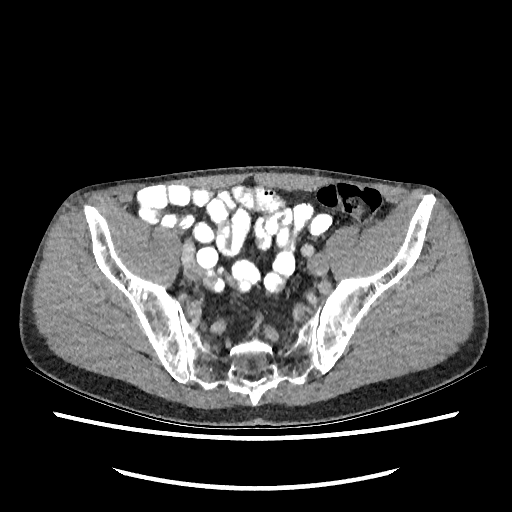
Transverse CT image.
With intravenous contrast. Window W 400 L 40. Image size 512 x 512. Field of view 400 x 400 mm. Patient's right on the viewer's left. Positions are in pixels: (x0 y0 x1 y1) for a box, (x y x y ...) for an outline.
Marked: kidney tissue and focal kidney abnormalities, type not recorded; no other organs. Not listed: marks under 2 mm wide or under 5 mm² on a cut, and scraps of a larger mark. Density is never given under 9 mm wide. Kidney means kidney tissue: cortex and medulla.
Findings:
This slice is roughly 12 cm below the level of the kidneys and shows no kidney.